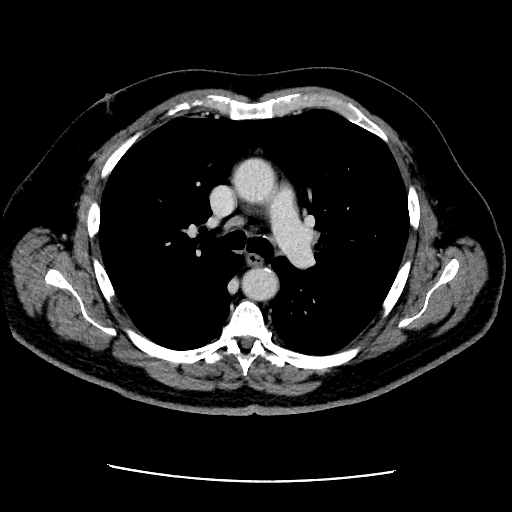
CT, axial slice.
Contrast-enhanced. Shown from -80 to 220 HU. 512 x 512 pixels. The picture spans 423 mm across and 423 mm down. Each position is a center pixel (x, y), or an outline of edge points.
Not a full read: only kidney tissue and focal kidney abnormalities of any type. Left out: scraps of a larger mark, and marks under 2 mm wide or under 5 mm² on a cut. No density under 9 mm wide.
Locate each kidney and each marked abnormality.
No kidney is on this slice, which lies roughly 17 cm above the level of the kidneys.